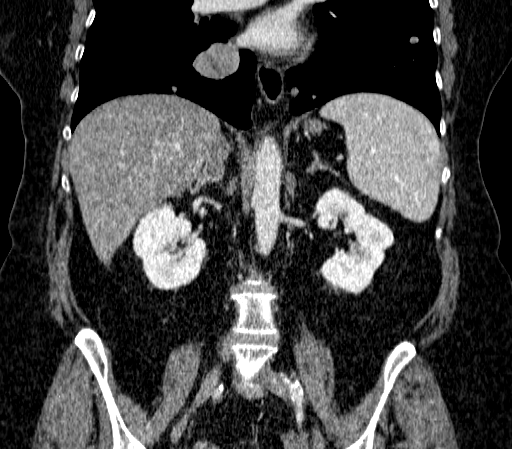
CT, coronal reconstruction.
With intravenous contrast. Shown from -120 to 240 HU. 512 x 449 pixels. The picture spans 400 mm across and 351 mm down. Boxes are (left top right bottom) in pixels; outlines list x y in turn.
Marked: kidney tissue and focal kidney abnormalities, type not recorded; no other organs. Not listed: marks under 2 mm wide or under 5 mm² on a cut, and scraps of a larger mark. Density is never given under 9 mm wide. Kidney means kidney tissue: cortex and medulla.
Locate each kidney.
The right renal parenchyma is at (132 207 208 292). The left renal parenchyma is at (314 188 395 294).
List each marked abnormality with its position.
No focal abnormality is marked in either kidney on this image.